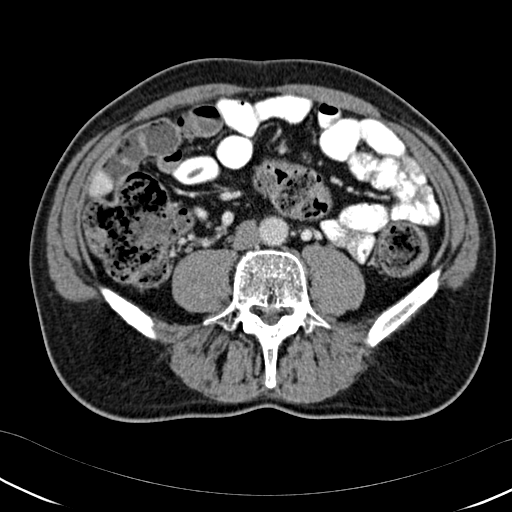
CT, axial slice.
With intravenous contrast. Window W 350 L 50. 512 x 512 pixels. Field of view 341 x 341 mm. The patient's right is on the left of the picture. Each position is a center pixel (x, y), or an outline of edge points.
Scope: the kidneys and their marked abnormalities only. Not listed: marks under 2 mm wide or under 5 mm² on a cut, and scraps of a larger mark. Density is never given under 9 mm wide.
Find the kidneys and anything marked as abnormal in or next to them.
The slice lies below the level of the kidneys, by less than 3 cm; no kidney tissue is cut.